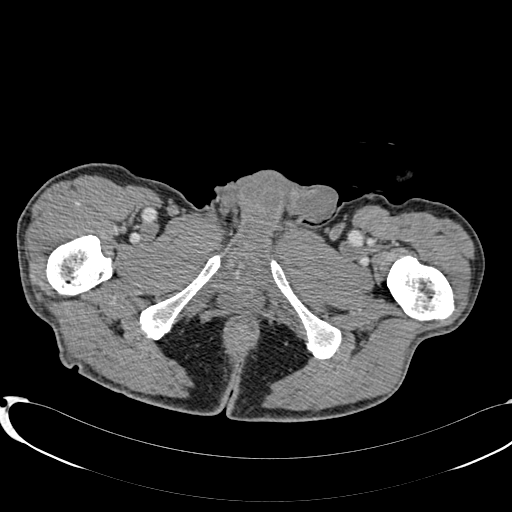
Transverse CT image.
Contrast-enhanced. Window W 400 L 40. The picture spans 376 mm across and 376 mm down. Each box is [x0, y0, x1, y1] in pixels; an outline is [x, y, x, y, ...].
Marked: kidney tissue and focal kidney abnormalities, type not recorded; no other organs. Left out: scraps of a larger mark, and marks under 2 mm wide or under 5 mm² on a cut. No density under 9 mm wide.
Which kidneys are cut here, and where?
The slice lies below the level of the kidneys, by about 24 cm; no kidney tissue is cut.
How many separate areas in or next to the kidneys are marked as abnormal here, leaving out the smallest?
None.